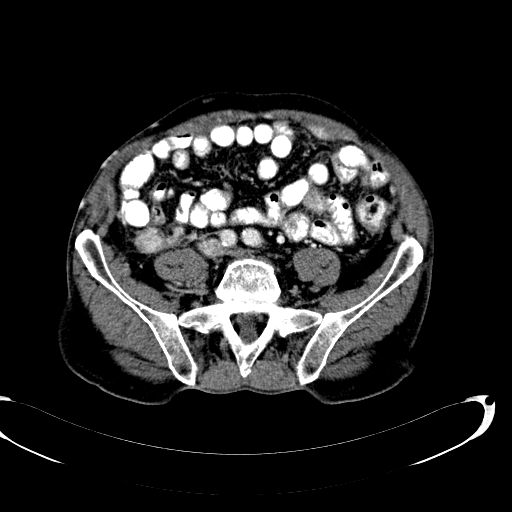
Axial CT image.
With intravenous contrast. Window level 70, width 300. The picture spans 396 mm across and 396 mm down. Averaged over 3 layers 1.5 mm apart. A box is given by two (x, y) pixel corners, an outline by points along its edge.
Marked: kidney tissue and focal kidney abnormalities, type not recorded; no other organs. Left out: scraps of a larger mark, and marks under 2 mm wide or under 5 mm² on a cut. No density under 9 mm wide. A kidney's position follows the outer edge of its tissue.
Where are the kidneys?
This slice is roughly 5 cm below the level of the kidney and shows no kidney.
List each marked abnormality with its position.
None.